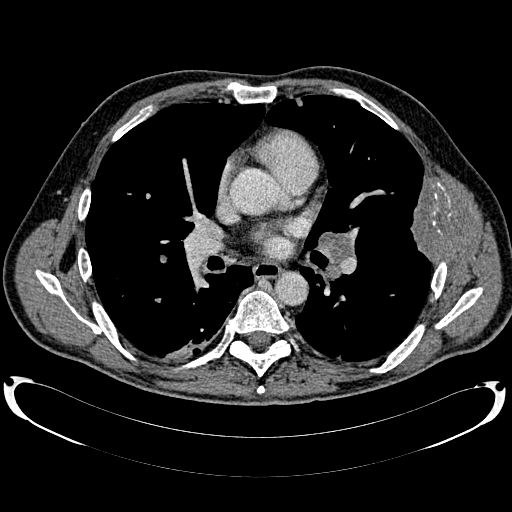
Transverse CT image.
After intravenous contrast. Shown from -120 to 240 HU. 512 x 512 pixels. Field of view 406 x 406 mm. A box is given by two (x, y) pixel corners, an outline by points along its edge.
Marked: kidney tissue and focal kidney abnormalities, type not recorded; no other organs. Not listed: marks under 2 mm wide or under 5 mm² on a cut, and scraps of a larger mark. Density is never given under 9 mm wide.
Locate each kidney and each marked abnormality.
No kidney is on this slice, which lies roughly 14 cm above the level of the kidneys.